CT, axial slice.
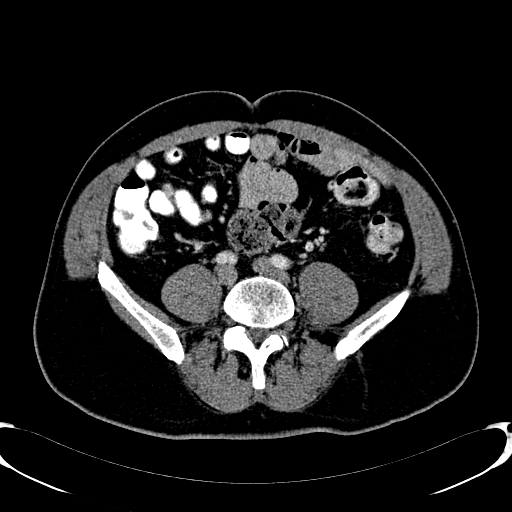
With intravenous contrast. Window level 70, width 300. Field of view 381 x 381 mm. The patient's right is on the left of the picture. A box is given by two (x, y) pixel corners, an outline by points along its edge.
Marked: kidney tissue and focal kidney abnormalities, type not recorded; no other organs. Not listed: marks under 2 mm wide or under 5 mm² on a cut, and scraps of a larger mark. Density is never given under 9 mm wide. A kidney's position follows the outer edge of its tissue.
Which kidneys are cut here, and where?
The slice lies below the level of the kidneys, by about 6 cm; no kidney tissue is cut.
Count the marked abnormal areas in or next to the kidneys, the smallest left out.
None.